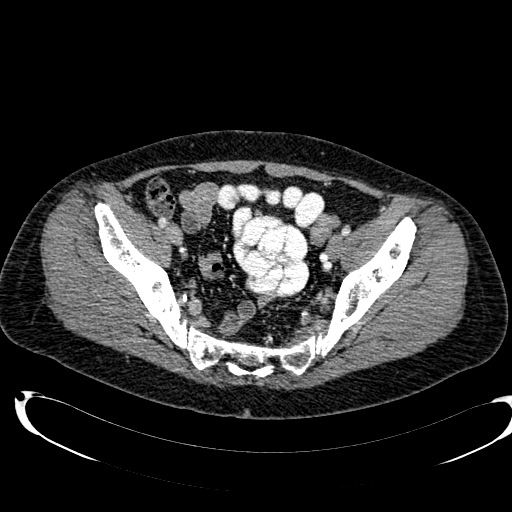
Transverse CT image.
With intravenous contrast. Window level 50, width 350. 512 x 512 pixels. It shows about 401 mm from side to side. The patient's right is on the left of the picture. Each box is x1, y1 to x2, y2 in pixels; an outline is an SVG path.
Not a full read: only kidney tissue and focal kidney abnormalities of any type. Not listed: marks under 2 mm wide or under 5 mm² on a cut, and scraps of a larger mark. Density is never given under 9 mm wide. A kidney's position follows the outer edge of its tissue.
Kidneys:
This slice is about 8 cm below the level of the kidneys and shows no kidney.